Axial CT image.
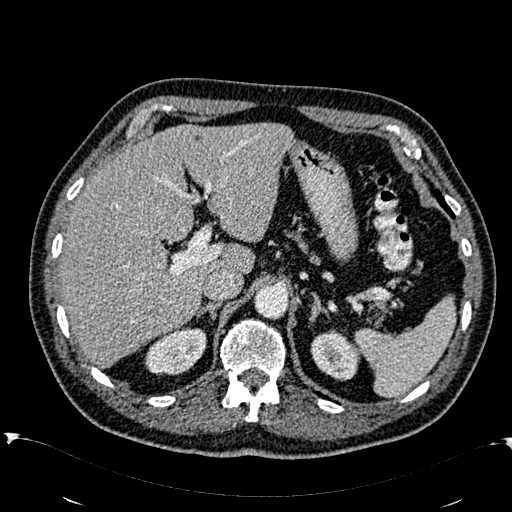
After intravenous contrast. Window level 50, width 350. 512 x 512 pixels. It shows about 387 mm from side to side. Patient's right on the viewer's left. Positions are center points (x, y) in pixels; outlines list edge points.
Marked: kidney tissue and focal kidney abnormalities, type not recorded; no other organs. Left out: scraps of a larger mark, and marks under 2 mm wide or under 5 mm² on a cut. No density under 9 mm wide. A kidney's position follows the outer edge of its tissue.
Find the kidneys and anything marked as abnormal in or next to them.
Right kidney tissue: outline (184, 329) (199, 329) (202, 330) (205, 334) (206, 349) (201, 358) (189, 370) (178, 374) (167, 375) (164, 372) (152, 373) (147, 370) (146, 353) (154, 343) (171, 333), at the level of its upper pole. Left kidney tissue: outline (329, 332) (340, 333) (342, 336) (345, 337) (347, 342) (351, 344) (355, 349) (357, 352) (357, 356) (359, 357) (359, 360) (357, 361) (355, 373) (352, 377) (346, 378) (345, 380) (332, 377) (330, 374) (325, 373) (323, 370) (321, 370) (315, 363) (314, 356) (312, 355) (312, 343) (314, 342) (316, 337), cut through its upper pole.
| Finding and side | Description | Size on this cut | Attenuation | Position |
|---|---|---|---|---|
| focal lesion, left kidney | only its edge is cut here | - | - | center (330, 359) |
No focal lesion is recorded in the right kidney on this cut.